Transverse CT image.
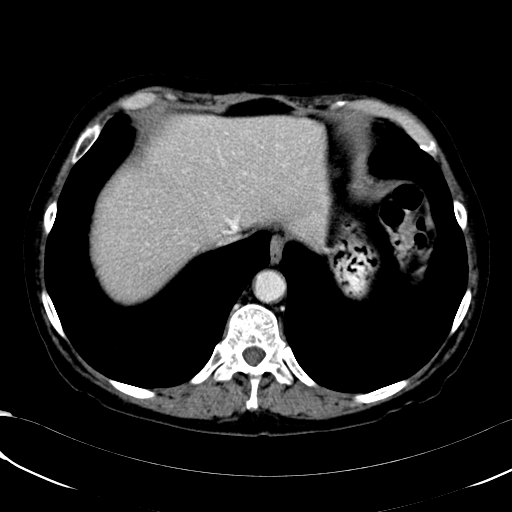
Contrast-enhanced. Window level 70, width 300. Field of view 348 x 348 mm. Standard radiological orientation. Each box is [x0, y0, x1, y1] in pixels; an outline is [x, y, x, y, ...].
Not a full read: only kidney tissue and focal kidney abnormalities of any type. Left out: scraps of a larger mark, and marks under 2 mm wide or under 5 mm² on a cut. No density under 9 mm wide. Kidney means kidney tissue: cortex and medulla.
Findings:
No kidney is on this slice, which lies about 4 cm above the level of the kidneys.